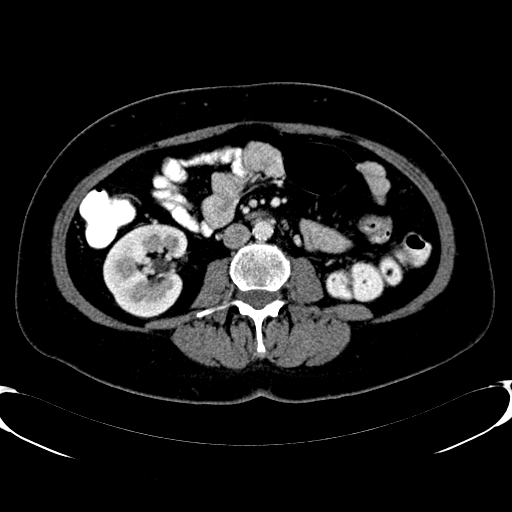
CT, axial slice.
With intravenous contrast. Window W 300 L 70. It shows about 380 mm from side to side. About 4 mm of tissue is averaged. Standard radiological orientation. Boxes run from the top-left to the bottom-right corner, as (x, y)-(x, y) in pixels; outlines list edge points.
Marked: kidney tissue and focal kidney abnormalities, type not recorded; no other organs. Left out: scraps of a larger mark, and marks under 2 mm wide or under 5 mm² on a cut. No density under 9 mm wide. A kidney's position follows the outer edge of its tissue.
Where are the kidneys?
The right renal parenchyma is at (101, 222)-(190, 319). The left kidney is absent.
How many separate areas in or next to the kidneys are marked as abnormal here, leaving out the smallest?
None.
The right kidney shows no marked abnormality here.